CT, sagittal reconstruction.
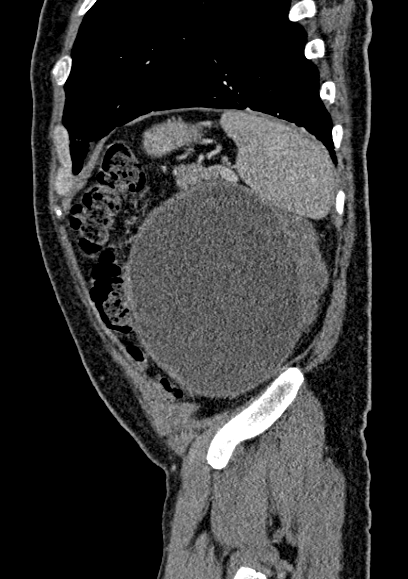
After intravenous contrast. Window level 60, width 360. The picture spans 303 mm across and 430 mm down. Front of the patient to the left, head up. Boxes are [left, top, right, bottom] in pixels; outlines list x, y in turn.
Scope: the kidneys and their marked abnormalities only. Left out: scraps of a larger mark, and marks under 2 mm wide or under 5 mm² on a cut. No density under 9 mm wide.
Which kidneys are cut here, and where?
Left kidney tissue: outline [276, 209, 296, 219, 309, 222, 309, 231, 321, 245, 325, 265, 325, 275, 322, 290, 310, 309, 308, 315, 301, 298, 301, 286, 296, 276, 295, 261, 293, 254, 288, 239, 277, 217].
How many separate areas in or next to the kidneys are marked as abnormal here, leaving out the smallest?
One.
Lesion of the left kidney, 160 x 133 mm, outline [209, 182, 223, 182, 241, 187, 250, 191, 276, 209, 277, 216, 290, 242, 293, 256, 295, 259, 296, 274, 301, 284, 301, 296, 307, 315, 307, 323, 302, 338, 282, 367, 277, 372, 272, 374, 273, 377, 253, 390, 226, 397, 207, 397, 204, 395, 194, 393, 180, 381, 177, 381, 173, 378, 158, 364, 147, 351, 138, 336, 132, 321, 131, 308, 126, 297, 125, 290, 125, 273, 128, 257, 132, 245, 143, 227, 160, 208, 163, 207, 178, 194, 189, 188]; attenuation near 10 HU, near water density.